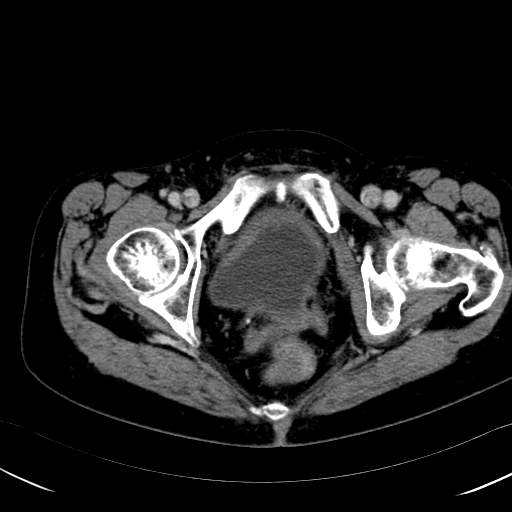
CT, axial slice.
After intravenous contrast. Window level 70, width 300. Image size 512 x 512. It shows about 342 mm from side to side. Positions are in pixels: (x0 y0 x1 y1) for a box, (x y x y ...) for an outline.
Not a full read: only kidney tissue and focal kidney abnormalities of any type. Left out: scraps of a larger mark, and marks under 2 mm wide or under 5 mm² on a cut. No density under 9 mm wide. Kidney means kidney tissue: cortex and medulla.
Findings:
The slice lies below the level of the kidneys, by about 15 cm; no kidney tissue is cut.